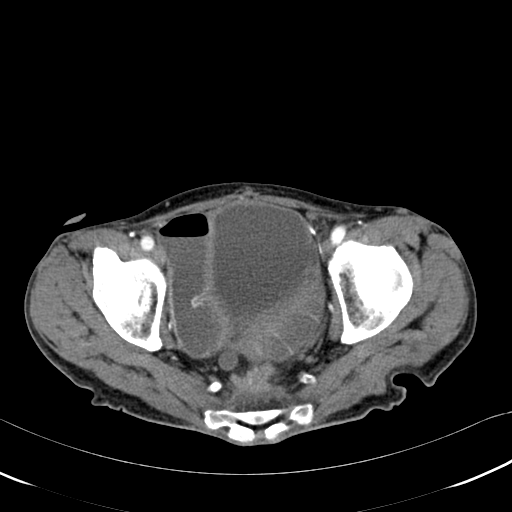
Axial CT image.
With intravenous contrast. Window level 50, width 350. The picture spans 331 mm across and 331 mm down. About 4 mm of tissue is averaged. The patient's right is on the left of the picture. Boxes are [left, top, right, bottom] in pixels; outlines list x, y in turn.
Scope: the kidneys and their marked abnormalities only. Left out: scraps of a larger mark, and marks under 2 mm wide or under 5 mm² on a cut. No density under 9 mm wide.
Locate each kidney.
This slice is roughly 16 cm below the level of the kidneys and shows no kidney.
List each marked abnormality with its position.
None.